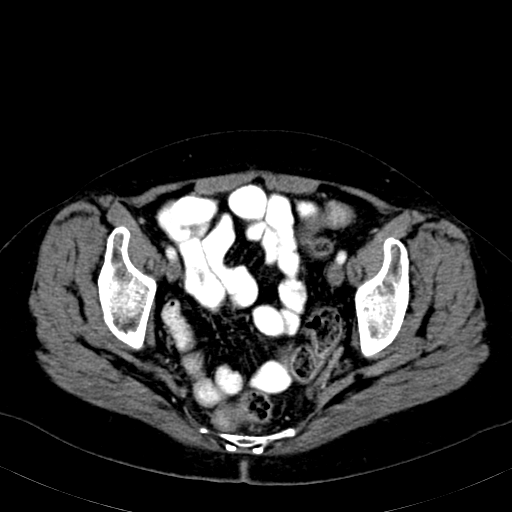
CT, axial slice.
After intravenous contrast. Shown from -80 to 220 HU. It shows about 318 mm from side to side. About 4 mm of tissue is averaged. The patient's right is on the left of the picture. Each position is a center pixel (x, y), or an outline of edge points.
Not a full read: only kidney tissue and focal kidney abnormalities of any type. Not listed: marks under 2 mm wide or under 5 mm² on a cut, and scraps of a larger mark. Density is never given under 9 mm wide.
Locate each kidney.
No kidney is on this slice, which lies roughly 15 cm below the level of the kidneys.
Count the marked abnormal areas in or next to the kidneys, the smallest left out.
None.